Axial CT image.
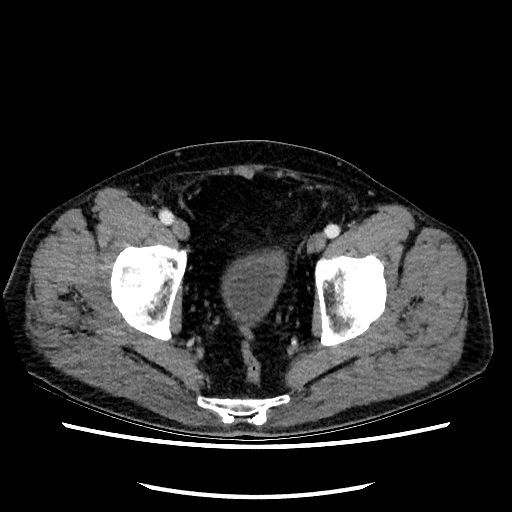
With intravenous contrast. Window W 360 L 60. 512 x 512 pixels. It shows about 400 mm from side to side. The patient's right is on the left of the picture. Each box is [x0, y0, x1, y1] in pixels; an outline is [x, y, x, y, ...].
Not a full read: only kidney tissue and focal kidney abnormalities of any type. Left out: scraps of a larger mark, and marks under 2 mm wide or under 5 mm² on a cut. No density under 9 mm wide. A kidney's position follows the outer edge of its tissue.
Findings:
The slice lies below the level of the kidneys, by about 16 cm; no kidney tissue is cut.